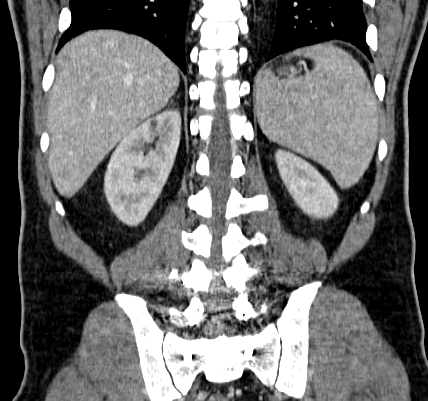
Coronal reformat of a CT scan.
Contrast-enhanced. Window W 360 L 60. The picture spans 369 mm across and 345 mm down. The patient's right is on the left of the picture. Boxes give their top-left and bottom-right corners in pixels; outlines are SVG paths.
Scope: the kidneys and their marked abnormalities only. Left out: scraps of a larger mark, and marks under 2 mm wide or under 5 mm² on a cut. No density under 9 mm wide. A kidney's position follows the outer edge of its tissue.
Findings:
Right kidney x1=102 y1=108 x2=183 y2=228. Left kidney x1=273 y1=148 x2=341 y2=220.
The right kidney has a lesion of 8 by 8 mm, upper pole, at x1=149 y1=118 x2=159 y2=129.
No lesion is recorded in the left kidney on this cut.